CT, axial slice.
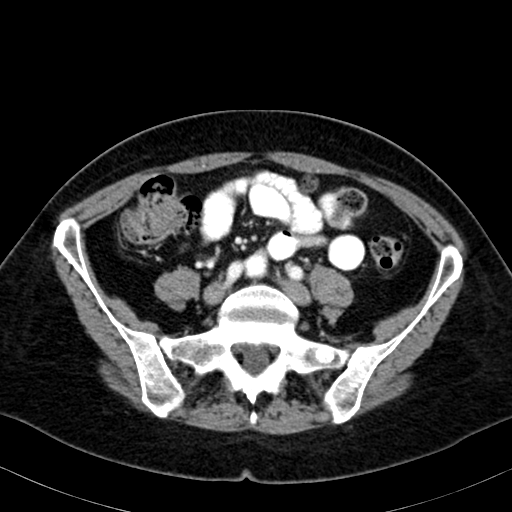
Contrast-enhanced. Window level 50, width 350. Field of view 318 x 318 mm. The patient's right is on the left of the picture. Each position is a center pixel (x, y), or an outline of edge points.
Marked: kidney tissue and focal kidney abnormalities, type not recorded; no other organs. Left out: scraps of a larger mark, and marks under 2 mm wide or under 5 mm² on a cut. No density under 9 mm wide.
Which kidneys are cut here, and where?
This slice is roughly 8 cm below the level of the kidneys and shows no kidney.
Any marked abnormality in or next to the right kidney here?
No.
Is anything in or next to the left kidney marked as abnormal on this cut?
No.